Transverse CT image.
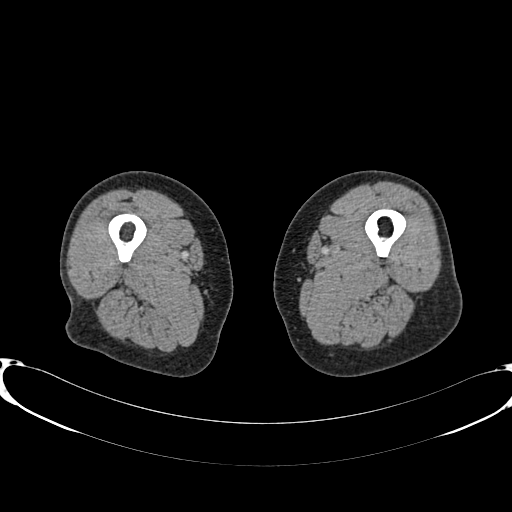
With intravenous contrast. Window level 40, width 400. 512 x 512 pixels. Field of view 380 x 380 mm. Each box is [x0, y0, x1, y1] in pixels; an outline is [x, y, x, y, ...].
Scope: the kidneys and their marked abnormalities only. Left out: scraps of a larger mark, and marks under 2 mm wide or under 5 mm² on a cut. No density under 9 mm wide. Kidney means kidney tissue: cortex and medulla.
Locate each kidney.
The slice lies below the level of the kidneys, by roughly 35 cm; no kidney tissue is cut.
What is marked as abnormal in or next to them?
None.